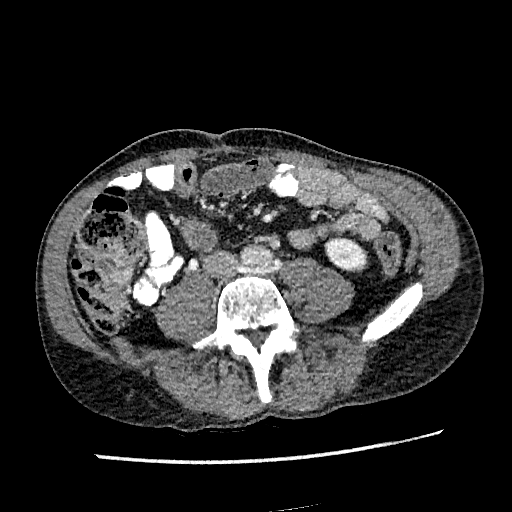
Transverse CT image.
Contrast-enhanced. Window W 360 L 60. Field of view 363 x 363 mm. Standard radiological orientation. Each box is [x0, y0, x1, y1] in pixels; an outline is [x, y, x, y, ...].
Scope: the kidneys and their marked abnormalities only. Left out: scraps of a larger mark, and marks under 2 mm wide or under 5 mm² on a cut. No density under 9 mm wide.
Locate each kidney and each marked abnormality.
No right kidney on this image. Left kidney tissue: [324, 236, 370, 273], at the level of its lower third.
The left kidney shows no marked focal lesion here.